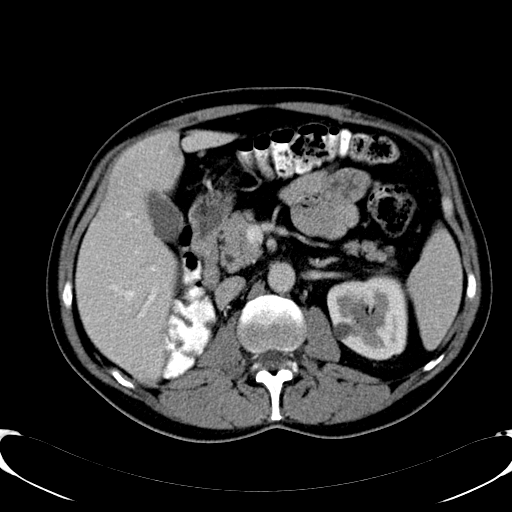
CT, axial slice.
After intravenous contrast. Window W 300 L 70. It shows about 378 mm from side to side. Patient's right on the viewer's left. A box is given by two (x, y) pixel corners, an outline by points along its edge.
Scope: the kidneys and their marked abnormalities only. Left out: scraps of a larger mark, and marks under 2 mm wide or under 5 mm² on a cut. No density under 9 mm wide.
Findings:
The right renal fossa holds no kidney. Left kidney tissue: outline (377, 275) (391, 276) (392, 278) (397, 279) (401, 283) (405, 293) (406, 315) (408, 316) (408, 324) (406, 325) (406, 344) (404, 351) (401, 354) (394, 355) (389, 359) (370, 359) (366, 356) (359, 354) (358, 352) (354, 351) (353, 349) (345, 345) (341, 340) (351, 335) (354, 331) (354, 328) (352, 325) (343, 322) (333, 325) (327, 304) (327, 296) (329, 290) (332, 287) (336, 286) (337, 284) (345, 282) (365, 282) (372, 276), at the level of its upper third.
Abnormality of the left kidney, posteromedial part, 15 x 13 mm, at (332, 321)-(355, 341); average density 20 HU, darker than the nearby kidney tissue (about 100 HU).